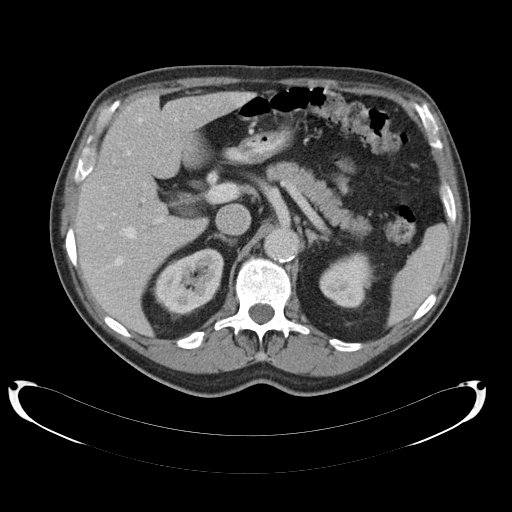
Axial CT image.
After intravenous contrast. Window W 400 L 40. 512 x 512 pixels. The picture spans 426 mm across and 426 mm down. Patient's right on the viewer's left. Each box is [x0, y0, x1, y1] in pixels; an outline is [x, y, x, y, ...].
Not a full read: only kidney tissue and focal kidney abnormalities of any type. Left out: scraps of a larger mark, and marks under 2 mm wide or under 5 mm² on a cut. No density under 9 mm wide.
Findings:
The right renal parenchyma is at [153, 247, 225, 316]; the slice crosses its upper pole. Left kidney [318, 250, 373, 310].
No focal abnormality is marked in either kidney on this image.